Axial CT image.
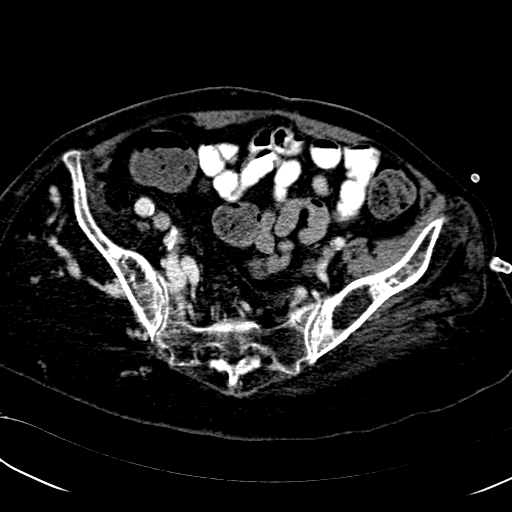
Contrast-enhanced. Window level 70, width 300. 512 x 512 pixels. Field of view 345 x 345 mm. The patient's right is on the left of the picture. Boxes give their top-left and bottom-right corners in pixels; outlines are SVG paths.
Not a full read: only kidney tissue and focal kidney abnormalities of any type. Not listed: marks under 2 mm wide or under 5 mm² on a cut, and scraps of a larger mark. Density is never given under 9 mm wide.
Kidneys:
This slice is roughly 11 cm below the level of the kidney and shows no kidney.